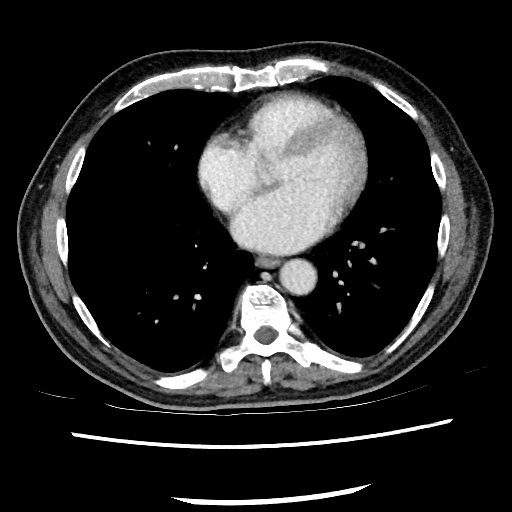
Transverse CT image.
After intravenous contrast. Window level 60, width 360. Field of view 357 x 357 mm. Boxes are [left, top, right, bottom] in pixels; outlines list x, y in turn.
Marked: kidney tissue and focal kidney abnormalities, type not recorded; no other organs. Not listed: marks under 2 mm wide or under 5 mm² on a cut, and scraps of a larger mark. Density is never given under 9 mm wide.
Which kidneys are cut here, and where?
No kidney is on this slice, which lies about 9 cm above the level of the kidneys.
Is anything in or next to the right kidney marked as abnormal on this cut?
No.
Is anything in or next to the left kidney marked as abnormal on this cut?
No.